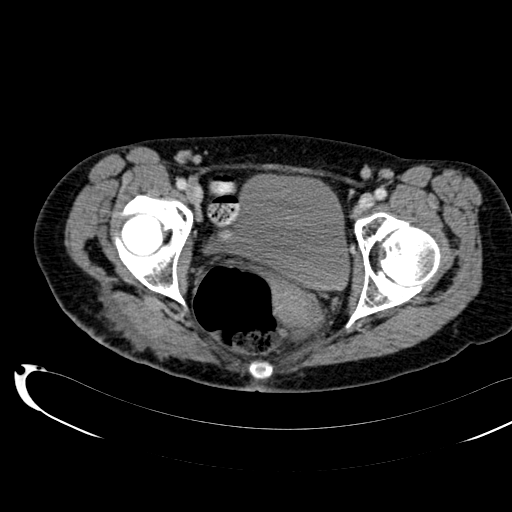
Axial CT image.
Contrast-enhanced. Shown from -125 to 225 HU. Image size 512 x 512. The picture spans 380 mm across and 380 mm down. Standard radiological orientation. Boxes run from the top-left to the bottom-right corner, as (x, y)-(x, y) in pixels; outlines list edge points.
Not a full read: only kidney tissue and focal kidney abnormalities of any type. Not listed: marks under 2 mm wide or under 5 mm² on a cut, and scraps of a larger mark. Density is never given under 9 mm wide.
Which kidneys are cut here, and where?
No kidney is on this slice, which lies about 19 cm below the level of the kidneys.
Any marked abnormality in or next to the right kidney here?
No.
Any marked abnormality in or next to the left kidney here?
No.